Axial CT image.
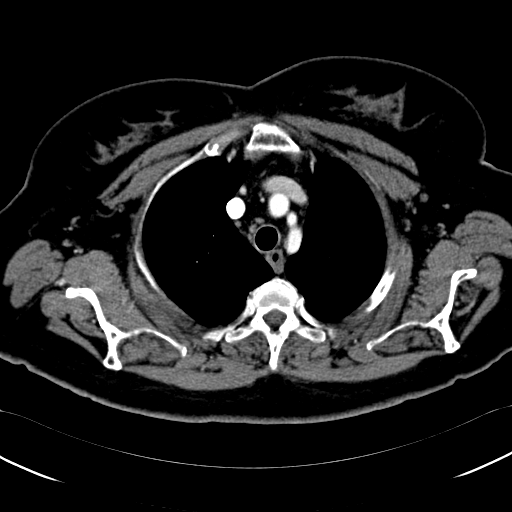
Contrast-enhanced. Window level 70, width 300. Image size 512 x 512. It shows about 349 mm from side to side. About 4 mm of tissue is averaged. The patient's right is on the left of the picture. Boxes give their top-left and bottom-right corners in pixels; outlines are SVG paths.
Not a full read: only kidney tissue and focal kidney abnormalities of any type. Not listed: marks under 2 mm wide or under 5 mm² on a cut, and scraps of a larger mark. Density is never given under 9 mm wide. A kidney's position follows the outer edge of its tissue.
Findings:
No kidney is on this slice, which lies roughly 18 cm above the level of the kidneys.